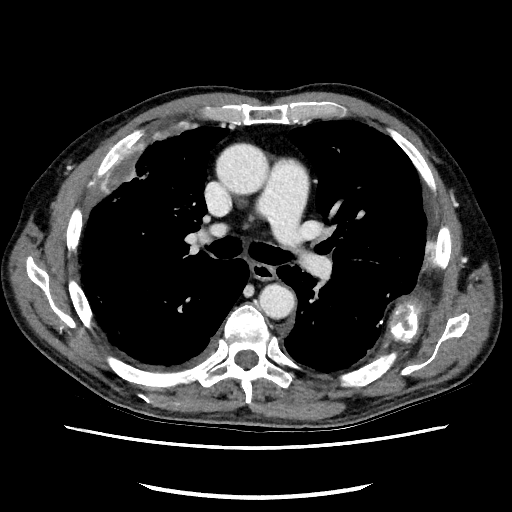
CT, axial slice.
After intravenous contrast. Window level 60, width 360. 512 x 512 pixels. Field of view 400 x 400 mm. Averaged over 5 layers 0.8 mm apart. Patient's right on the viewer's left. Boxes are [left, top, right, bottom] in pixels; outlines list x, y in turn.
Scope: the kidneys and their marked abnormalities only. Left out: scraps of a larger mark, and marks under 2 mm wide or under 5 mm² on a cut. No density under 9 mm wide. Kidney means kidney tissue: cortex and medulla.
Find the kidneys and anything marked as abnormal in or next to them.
This slice is roughly 14 cm above the level of the kidneys and shows no kidney.